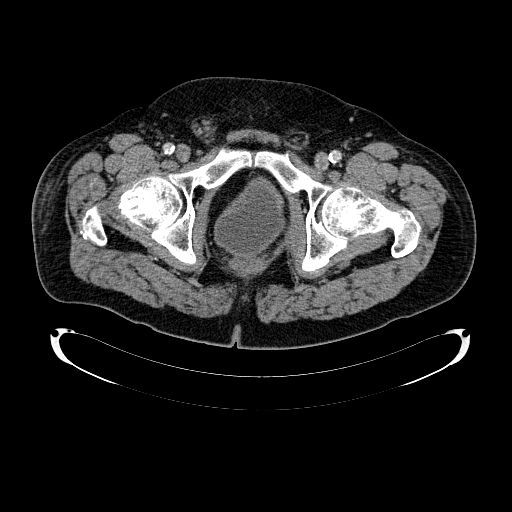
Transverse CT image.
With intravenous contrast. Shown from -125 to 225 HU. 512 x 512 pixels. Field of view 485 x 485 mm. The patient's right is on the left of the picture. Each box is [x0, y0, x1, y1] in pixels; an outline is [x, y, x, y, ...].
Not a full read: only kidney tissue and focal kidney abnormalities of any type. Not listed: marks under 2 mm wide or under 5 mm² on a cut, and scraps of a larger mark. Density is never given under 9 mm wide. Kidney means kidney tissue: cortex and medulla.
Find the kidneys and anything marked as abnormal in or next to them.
No kidney is on this slice, which lies roughly 17 cm below the level of the kidneys.